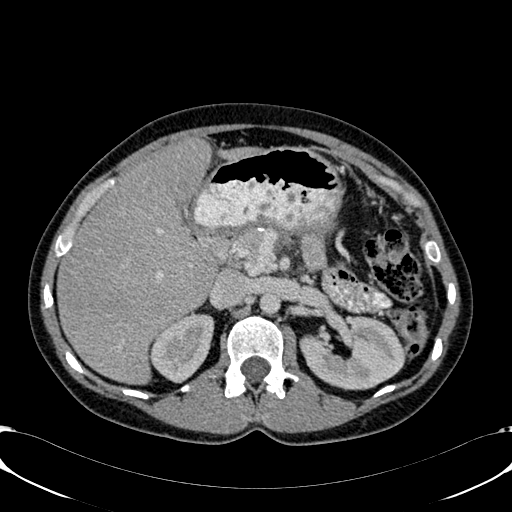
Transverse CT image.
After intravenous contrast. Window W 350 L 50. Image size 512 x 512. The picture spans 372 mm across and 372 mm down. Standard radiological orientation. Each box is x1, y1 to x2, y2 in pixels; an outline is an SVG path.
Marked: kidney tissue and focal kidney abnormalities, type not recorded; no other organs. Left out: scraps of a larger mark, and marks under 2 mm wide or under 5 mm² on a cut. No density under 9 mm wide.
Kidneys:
Right kidney tissue: outline M189 315H209L212 317L214 322V330L211 346L207 354L206 360L200 368L183 383H175L167 379L155 368L151 359L150 349L154 339L164 328Z; the slice crosses its upper third. Left kidney tissue: outline M352 318H372L382 323L395 334L399 340L404 354V365L396 374L367 390L342 389L326 383L310 369L299 349V340L302 336H320L323 338L314 339L321 341H318V342H332L328 343L334 344L335 350L332 354L333 355L341 356L345 360L348 359L352 354L355 341L350 324Z, at the level of its middle third.
No focal abnormality is marked in either kidney on this image.